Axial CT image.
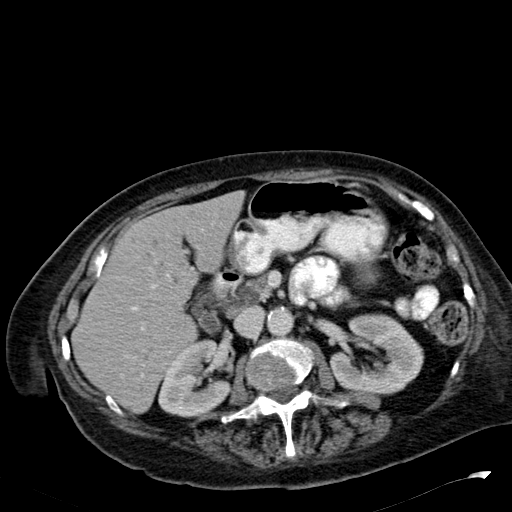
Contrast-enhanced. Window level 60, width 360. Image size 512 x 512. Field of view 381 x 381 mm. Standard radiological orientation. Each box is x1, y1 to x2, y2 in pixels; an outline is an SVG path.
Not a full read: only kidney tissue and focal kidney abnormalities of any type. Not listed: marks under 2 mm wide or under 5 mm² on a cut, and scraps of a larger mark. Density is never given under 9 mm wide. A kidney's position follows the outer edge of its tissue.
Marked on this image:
The right renal parenchyma is at x1=156 y1=339 x2=232 y2=419, cut through its middle third. Left kidney x1=328 y1=314 x2=426 y2=396.
The right kidney shows no marked abnormality here.